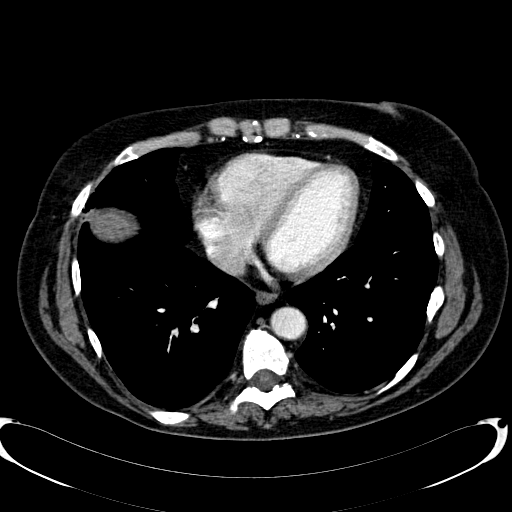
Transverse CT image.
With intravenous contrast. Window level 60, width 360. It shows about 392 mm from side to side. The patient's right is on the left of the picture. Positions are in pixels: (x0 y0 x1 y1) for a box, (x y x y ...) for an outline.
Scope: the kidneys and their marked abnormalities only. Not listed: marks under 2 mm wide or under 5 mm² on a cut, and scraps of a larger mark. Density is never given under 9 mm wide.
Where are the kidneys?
This slice is roughly 10 cm above the level of the kidneys and shows no kidney.
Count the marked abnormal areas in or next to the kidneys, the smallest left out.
None.